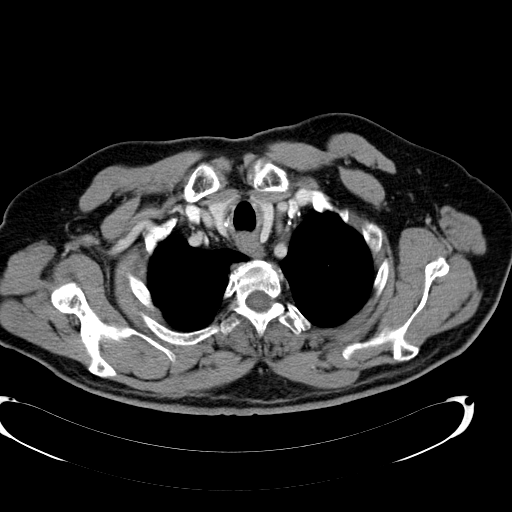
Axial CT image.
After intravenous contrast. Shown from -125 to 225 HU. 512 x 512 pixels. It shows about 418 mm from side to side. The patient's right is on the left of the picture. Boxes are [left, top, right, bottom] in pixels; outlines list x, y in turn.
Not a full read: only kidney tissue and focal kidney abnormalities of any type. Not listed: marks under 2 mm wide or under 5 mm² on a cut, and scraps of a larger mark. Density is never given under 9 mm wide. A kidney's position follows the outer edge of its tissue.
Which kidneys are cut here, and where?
The slice lies above the level of the kidneys, by roughly 25 cm; no kidney tissue is cut.
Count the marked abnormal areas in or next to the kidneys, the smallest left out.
None.